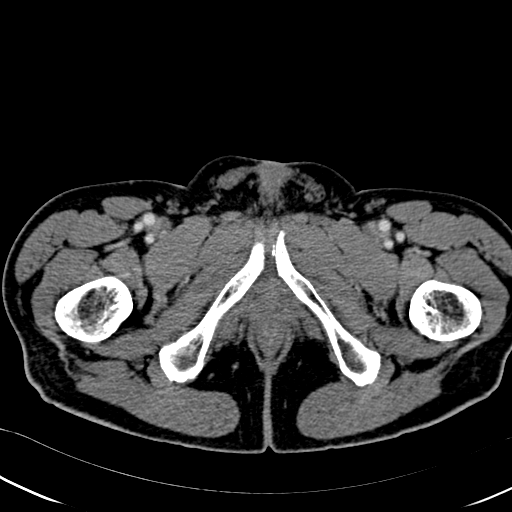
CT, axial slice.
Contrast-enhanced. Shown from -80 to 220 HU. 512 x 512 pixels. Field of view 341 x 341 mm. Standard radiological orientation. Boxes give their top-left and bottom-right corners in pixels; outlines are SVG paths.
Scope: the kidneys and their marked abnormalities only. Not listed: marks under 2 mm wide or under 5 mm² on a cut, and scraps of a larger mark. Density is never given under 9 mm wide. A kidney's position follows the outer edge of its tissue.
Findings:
This slice is about 23 cm below the level of the kidneys and shows no kidney.